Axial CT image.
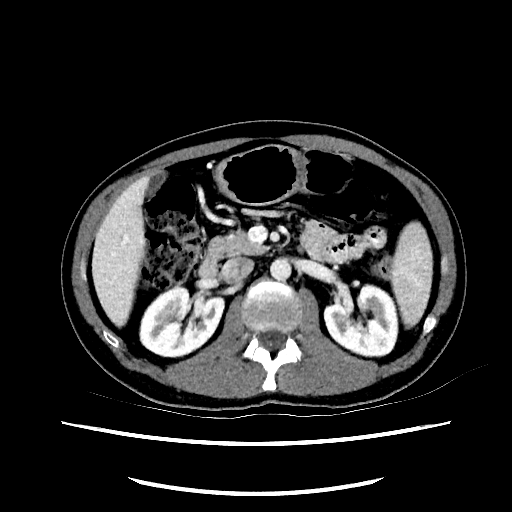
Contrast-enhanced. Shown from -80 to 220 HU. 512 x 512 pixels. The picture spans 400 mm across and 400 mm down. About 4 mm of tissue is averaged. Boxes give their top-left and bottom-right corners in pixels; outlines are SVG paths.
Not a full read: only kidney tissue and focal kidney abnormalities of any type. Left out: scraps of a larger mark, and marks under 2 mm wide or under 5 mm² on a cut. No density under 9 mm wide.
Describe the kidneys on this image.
Right kidney tissue: outline M176 288H184L188 292V308L184 318L181 320V332L182 334L188 326L197 323L200 320L206 303L209 301L215 298L223 299L225 302V309L221 315L216 331L208 340L191 352L186 353V356L163 357L159 356L158 354L144 346L141 341V327L143 318L152 303L164 293Z. Left kidney tissue: outline M363 285H372L384 290L390 296L397 311L399 322L398 335L392 351L385 356H362L342 347L333 339L324 320V311L328 306H341L353 320L360 324L363 328L366 329L368 327V321L372 318L374 313L370 309L366 316H363V311L360 308V296Z, at the level of its middle third.
No focal lesion is recorded in either kidney on this cut.